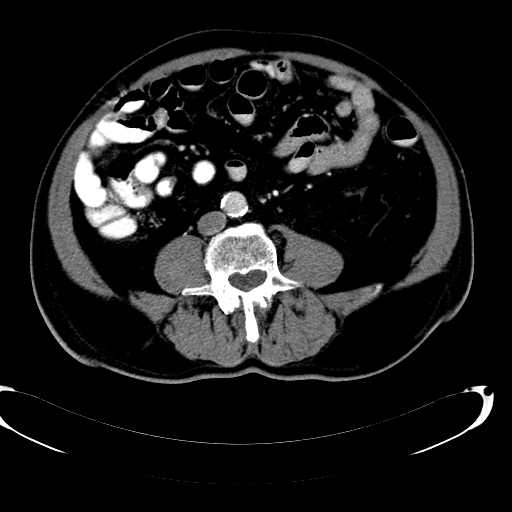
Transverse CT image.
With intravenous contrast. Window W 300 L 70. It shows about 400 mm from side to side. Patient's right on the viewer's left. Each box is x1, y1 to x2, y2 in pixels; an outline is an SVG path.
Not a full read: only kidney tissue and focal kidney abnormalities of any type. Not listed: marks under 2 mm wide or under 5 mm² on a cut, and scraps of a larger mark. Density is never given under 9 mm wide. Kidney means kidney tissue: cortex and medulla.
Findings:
The slice lies below the level of the kidney, by less than 3 cm; no kidney tissue is cut.